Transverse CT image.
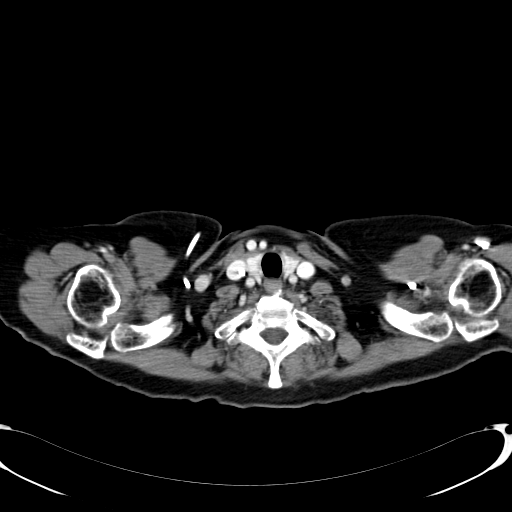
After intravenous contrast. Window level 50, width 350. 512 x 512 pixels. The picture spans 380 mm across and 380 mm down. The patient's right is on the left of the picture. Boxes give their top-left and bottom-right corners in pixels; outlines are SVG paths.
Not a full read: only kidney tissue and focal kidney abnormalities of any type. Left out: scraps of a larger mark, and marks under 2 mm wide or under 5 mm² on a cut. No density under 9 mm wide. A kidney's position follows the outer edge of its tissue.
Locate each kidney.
The slice lies above the level of the kidneys, by about 27 cm; no kidney tissue is cut.
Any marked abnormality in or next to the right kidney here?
No.
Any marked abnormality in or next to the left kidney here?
No.